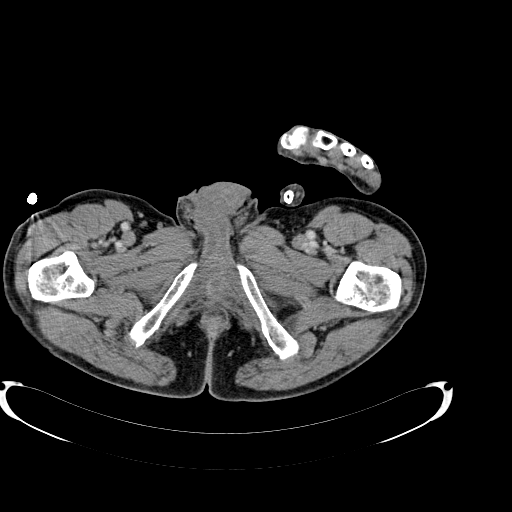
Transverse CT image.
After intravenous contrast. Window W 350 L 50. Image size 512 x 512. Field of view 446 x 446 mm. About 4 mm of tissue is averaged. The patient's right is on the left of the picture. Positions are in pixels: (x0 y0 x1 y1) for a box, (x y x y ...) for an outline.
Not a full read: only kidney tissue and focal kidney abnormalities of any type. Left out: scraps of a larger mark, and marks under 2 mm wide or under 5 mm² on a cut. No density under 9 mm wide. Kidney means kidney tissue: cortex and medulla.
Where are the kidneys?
No kidney is on this slice, which lies roughly 22 cm below the level of the kidneys.
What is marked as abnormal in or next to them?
None.